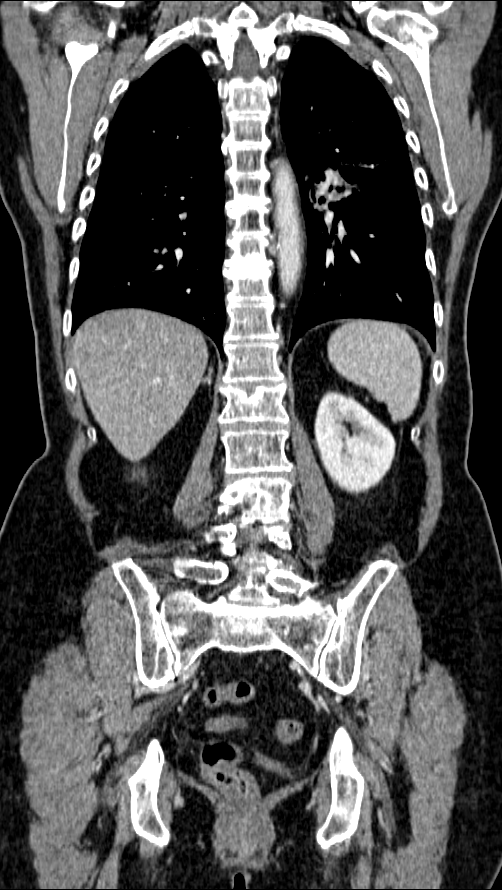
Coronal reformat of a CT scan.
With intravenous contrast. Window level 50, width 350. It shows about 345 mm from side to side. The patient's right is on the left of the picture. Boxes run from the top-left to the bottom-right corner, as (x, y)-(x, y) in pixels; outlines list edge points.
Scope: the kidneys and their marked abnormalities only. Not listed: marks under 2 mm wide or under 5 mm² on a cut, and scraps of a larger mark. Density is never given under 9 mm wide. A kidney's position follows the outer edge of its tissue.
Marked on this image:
No right kidney on this image. The left renal parenchyma is at (313, 391)-(397, 493).
The left kidney shows no marked focal abnormality here.